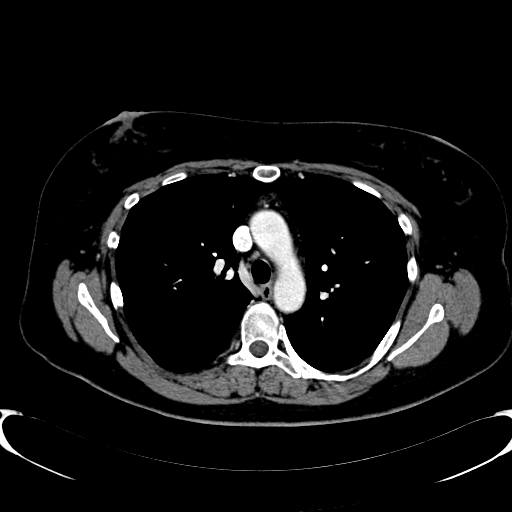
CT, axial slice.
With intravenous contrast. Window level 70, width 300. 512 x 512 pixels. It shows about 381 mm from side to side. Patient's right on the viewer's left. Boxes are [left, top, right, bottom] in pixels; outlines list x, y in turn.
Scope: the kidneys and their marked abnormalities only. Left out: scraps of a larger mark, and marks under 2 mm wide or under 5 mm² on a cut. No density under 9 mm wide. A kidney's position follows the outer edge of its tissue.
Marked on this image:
The slice lies above the level of the kidneys, by roughly 19 cm; no kidney tissue is cut.